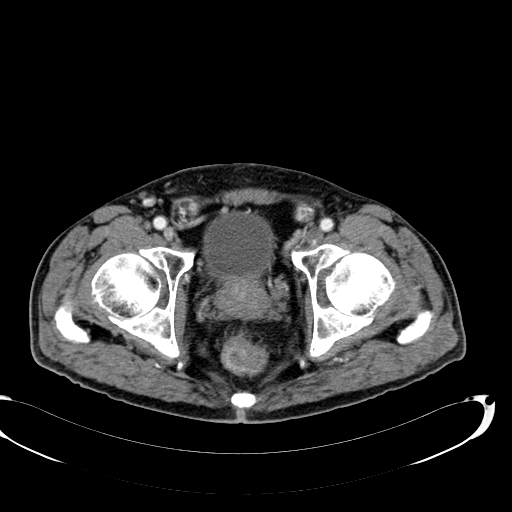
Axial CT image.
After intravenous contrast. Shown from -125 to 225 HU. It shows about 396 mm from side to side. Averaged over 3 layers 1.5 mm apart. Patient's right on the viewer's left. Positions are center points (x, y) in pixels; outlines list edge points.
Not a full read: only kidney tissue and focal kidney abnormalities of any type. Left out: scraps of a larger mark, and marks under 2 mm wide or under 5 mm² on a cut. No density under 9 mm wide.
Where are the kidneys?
The slice lies below the level of the kidney, by about 16 cm; no kidney tissue is cut.
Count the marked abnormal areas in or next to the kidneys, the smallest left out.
None.